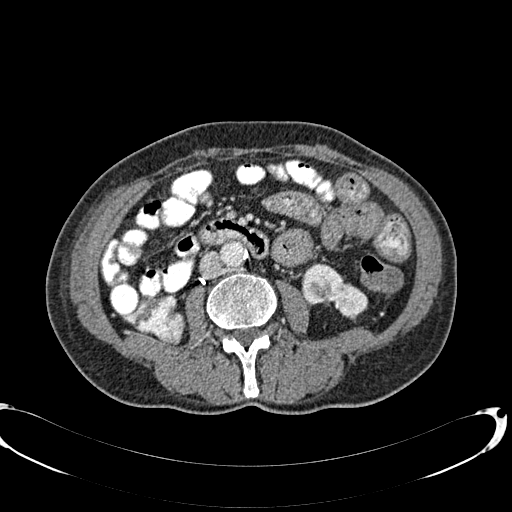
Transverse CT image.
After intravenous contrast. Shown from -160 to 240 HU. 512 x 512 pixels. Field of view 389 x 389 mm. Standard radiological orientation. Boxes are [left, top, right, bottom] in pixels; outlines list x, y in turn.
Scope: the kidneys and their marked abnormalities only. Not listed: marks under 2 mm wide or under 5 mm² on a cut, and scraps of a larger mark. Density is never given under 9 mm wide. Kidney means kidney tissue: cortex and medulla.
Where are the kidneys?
The right kidney is not seen on this cut. Left kidney [300, 263, 371, 319]; the slice crosses its lower third.
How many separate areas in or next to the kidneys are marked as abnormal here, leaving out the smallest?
One.
Left renal abnormality, at [310, 281, 320, 289]; seen only at its margin on this cut.